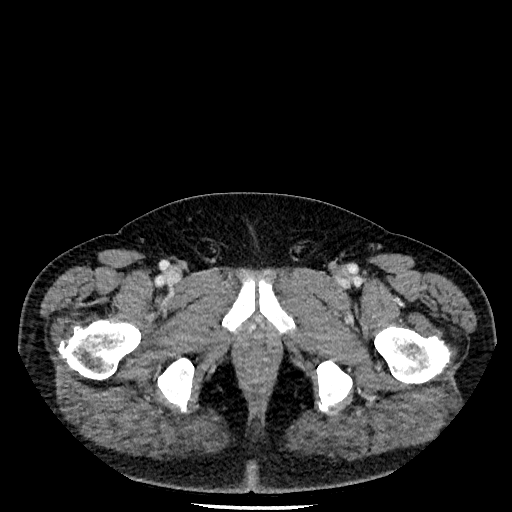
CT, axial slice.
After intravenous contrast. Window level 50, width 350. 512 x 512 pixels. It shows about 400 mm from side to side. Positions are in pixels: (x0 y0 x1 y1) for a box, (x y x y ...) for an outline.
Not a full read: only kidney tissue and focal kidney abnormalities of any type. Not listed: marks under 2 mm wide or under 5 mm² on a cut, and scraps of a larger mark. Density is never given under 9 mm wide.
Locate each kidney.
No kidney is on this slice, which lies roughly 19 cm below the level of the kidney.
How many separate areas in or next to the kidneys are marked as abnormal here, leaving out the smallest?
None.